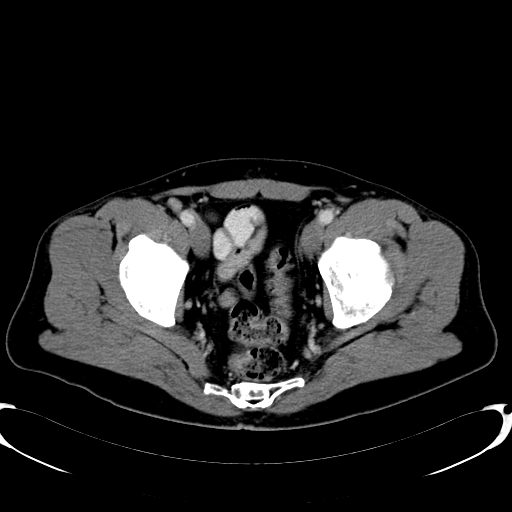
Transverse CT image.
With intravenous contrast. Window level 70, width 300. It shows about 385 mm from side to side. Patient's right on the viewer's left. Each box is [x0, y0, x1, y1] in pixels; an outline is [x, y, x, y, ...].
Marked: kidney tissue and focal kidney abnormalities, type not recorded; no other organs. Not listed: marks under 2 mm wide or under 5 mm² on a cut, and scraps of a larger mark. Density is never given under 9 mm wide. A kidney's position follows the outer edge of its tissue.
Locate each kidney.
The slice lies below the level of the kidneys, by about 13 cm; no kidney tissue is cut.
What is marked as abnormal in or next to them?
None.